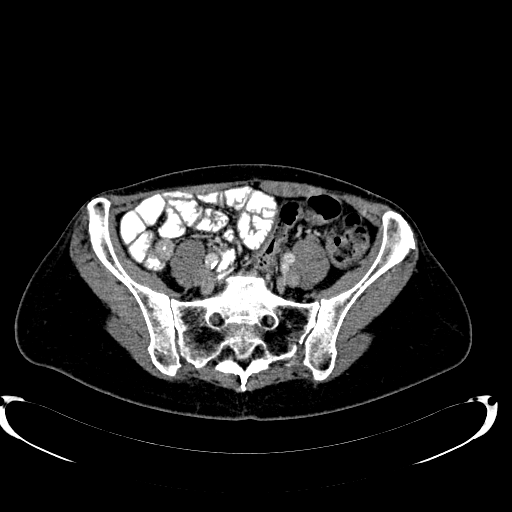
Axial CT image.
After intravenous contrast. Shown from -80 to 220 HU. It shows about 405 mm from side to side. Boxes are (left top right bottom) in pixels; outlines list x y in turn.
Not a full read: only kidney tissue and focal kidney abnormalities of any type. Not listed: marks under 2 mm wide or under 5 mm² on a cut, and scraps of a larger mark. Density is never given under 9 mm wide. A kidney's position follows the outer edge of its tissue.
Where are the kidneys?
This slice is about 8 cm below the level of the kidney and shows no kidney.
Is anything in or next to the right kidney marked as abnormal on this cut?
No.
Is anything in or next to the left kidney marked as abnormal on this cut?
No.